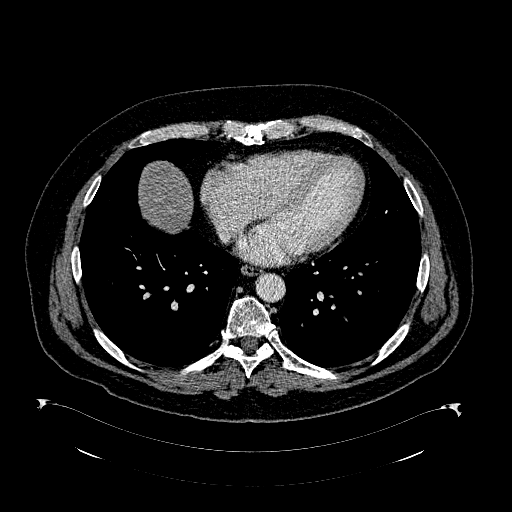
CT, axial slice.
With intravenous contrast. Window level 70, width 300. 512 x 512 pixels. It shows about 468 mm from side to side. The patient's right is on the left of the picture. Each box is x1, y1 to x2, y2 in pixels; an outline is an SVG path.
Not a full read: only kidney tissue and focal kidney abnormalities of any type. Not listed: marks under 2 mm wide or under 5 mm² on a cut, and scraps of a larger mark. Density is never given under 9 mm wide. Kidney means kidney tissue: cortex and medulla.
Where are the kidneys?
The slice lies above the level of the kidneys, by roughly 9 cm; no kidney tissue is cut.
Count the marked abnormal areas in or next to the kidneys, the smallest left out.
None.